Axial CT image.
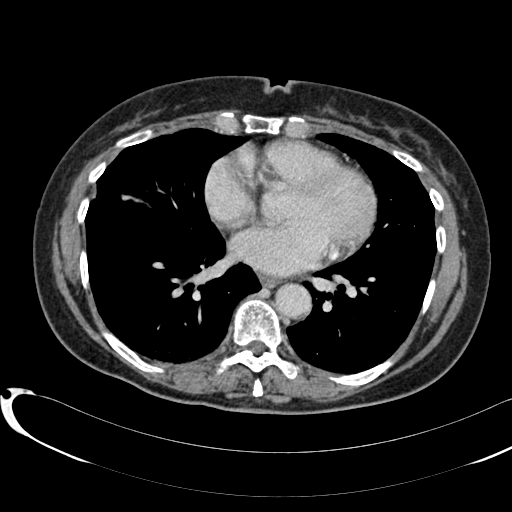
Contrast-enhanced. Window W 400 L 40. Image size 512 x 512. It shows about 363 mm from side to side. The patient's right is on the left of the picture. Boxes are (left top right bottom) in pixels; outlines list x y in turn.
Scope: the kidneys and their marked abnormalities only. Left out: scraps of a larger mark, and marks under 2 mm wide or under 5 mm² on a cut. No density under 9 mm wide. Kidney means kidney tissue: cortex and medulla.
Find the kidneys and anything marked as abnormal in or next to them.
No kidney is on this slice, which lies roughly 10 cm above the level of the kidneys.